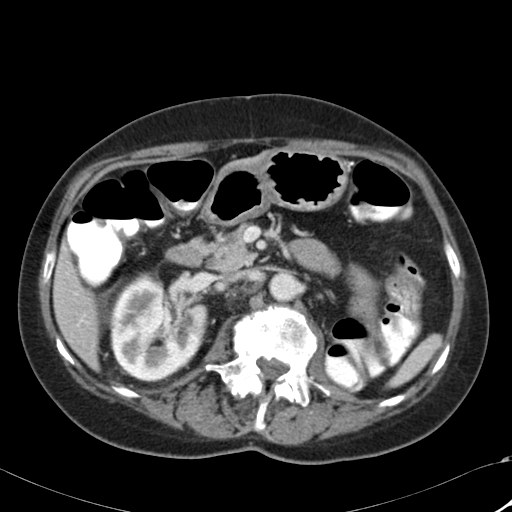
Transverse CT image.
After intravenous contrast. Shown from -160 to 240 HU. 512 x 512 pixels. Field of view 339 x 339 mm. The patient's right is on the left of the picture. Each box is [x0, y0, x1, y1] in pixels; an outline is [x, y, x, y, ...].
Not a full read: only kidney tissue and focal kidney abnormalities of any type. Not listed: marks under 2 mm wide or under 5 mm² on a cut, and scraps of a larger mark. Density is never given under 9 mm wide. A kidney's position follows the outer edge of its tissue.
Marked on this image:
Right kidney tissue: [110, 275, 207, 383]; the slice crosses its mid portion. The left kidney is absent.